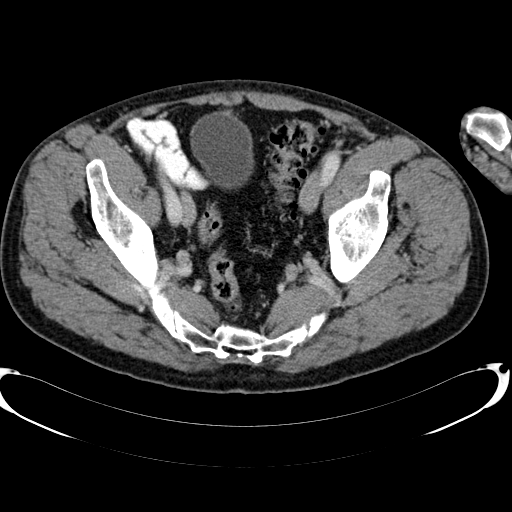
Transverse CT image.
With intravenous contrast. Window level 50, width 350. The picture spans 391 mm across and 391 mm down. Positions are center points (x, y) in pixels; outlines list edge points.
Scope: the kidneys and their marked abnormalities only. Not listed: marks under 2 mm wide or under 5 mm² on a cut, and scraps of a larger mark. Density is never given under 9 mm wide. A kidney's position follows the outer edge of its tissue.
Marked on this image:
No kidney is on this slice, which lies roughly 12 cm below the level of the kidneys.